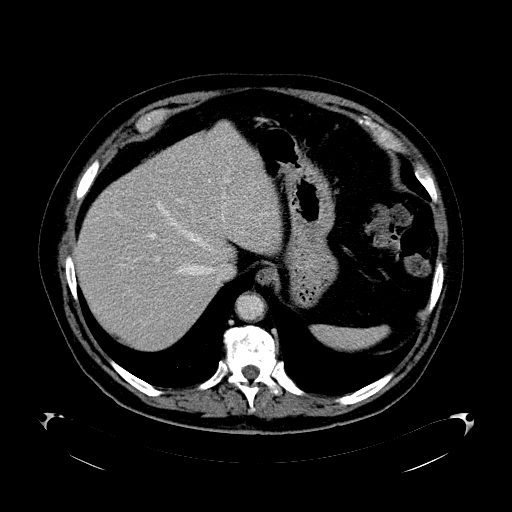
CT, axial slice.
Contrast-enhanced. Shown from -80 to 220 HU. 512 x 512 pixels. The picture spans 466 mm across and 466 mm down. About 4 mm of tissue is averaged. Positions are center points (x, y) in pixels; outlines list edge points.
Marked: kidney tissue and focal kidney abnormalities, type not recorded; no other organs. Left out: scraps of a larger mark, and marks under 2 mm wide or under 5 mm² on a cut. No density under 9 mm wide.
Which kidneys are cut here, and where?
The slice lies above the level of the kidneys, by about 7 cm; no kidney tissue is cut.
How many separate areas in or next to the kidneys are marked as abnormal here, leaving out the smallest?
None.